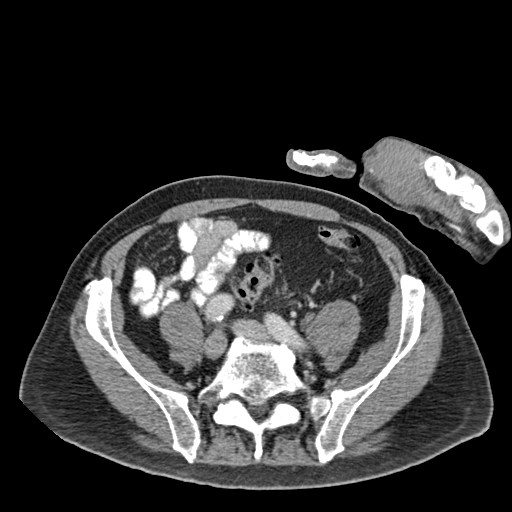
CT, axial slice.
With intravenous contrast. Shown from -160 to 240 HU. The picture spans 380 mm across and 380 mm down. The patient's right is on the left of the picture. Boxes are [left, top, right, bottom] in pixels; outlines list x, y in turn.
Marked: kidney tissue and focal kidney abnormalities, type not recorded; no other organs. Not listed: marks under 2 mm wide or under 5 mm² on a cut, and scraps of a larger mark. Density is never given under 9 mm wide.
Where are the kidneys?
The slice lies below the level of the kidney, by roughly 5 cm; no kidney tissue is cut.
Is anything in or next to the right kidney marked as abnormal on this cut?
No.
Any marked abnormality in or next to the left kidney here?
No.